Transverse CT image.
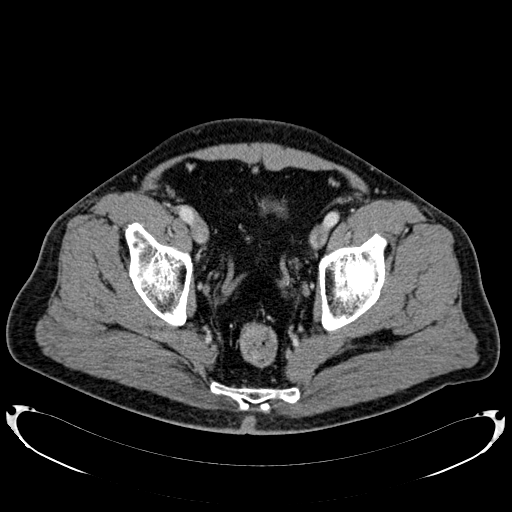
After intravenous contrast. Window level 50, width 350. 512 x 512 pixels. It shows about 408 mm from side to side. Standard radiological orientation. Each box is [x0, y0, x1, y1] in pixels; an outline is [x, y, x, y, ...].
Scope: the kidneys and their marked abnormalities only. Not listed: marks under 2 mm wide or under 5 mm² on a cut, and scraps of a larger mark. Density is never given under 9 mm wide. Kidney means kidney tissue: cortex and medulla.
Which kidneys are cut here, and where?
The slice lies below the level of the kidneys, by about 11 cm; no kidney tissue is cut.
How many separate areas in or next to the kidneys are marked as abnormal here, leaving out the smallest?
None.